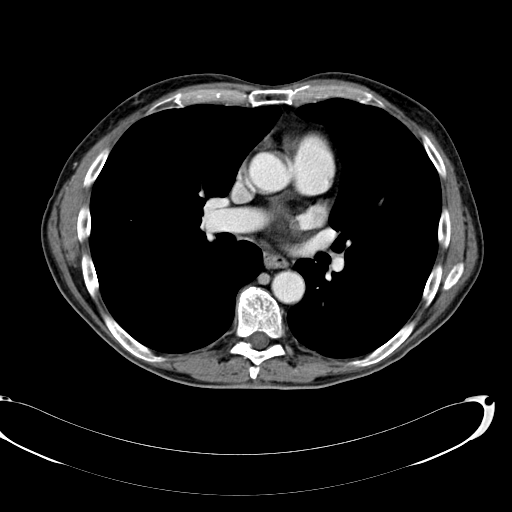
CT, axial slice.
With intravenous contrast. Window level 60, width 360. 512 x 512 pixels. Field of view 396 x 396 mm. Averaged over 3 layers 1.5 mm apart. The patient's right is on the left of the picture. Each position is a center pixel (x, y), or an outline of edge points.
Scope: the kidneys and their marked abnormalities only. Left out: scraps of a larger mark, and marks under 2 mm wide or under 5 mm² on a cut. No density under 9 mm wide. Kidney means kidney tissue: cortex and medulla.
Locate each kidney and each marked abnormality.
This slice is roughly 12 cm above the level of the kidney and shows no kidney.